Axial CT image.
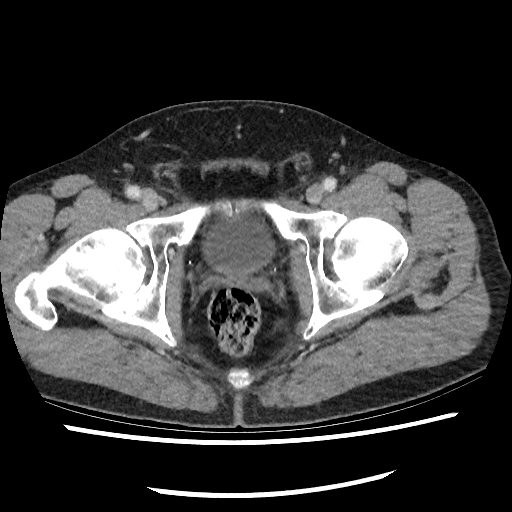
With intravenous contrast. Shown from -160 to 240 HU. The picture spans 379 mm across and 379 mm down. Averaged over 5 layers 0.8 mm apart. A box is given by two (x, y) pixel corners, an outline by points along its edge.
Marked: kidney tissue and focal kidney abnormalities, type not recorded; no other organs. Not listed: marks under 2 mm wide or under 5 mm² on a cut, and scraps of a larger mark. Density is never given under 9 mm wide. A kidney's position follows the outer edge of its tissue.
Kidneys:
The slice lies below the level of the kidneys, by roughly 19 cm; no kidney tissue is cut.